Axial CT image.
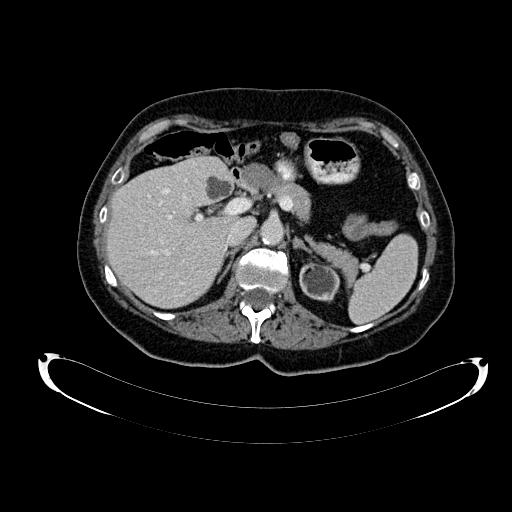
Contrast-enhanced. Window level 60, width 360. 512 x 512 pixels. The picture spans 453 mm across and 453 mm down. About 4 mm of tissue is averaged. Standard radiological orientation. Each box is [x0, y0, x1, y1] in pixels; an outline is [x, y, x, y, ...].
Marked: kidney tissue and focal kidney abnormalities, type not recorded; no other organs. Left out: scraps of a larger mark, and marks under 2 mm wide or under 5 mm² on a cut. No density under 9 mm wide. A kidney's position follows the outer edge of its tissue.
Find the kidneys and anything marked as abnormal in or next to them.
No right kidney on this image. Left kidney tissue: [297, 262, 342, 303].
The left kidney shows no marked lesion here.